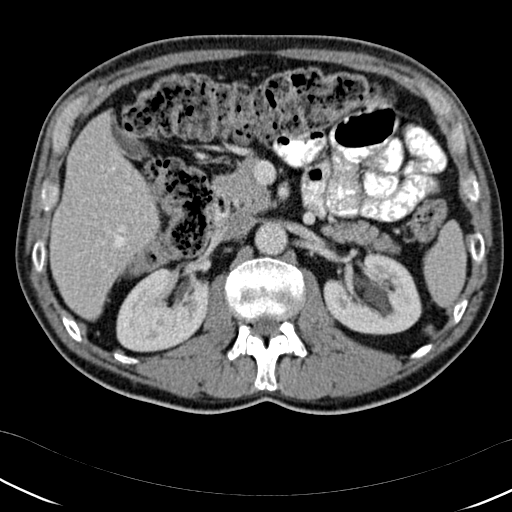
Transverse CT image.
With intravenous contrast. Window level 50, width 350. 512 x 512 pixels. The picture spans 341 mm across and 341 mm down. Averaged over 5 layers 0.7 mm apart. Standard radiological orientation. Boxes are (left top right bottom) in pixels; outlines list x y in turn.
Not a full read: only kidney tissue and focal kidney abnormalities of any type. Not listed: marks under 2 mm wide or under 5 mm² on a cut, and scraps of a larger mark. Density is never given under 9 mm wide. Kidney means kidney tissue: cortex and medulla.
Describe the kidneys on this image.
The right renal parenchyma is at (115 267 209 353), at the level of its interpolar region. Left kidney tissue: (323 254 422 336), cut through its interpolar region.
No focal abnormality is marked in either kidney on this image.